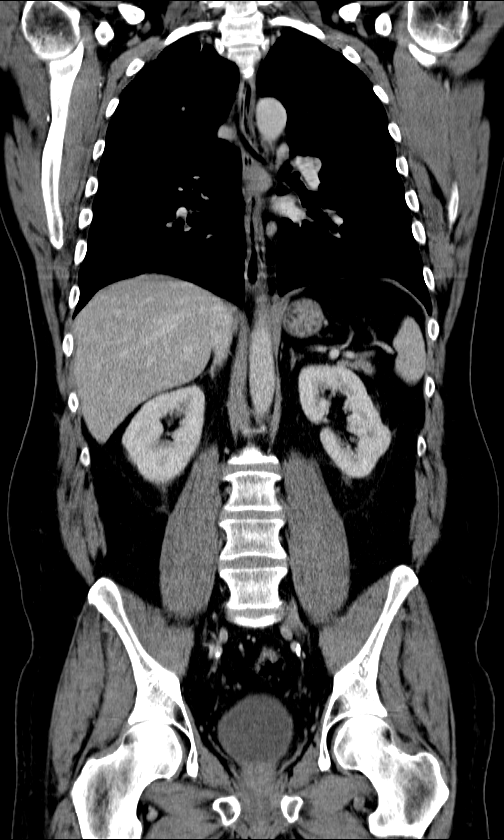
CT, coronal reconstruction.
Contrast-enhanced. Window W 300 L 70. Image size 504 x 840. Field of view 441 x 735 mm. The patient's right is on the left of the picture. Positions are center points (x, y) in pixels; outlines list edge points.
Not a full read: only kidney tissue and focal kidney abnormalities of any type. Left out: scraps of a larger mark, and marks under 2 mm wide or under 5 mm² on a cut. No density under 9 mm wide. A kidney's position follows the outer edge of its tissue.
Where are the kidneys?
Right kidney tissue: outline (192, 385) (199, 386) (205, 396) (204, 418) (199, 442) (180, 474) (167, 482) (152, 481) (146, 478) (141, 473) (136, 462) (130, 456) (123, 444) (123, 435) (130, 423) (137, 416) (139, 411) (150, 399) (163, 393) (169, 393) (177, 389) (182, 389). Left kidney tissue: outline (336, 365) (340, 365) (355, 374) (362, 382) (367, 394) (375, 404) (380, 418) (391, 431) (390, 443) (378, 463) (365, 476) (360, 478) (350, 476) (333, 461) (321, 441) (322, 427) (314, 424) (308, 418) (303, 410) (303, 406) (300, 400) (299, 376) (306, 367).
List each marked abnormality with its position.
No focal abnormality is marked in either kidney on this image.